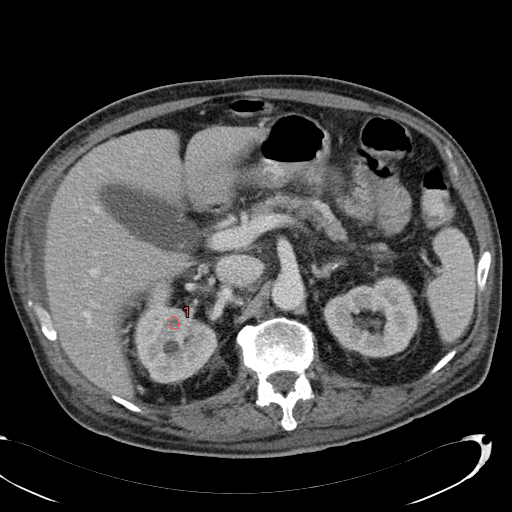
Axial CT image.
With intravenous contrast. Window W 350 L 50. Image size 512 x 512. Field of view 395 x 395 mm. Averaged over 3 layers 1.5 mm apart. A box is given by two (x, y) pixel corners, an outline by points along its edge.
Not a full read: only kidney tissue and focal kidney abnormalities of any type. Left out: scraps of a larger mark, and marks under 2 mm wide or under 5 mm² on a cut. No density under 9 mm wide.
Right kidney tissue: (133, 279)-(220, 386). Left kidney tissue: (322, 275)-(419, 360), cut through its upper pole.
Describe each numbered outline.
1. Abnormality of the right kidney, anterior part, 8 mm.